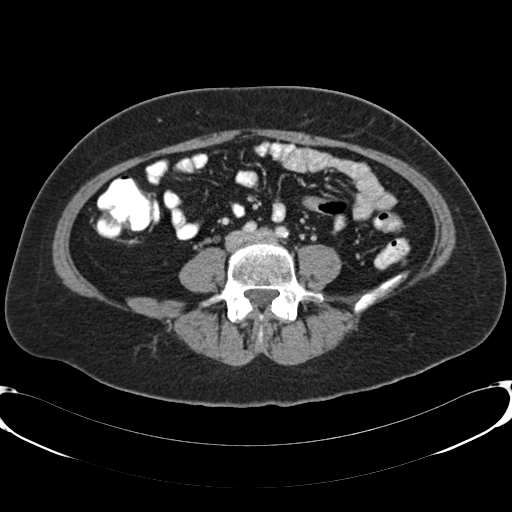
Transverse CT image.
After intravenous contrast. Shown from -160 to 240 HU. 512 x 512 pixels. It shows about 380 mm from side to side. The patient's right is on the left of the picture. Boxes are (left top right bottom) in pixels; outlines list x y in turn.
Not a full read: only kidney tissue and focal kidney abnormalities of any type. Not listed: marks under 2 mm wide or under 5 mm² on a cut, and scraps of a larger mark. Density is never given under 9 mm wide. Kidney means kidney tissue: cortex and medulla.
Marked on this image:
This slice is less than 3 cm below the level of the kidney and shows no kidney.